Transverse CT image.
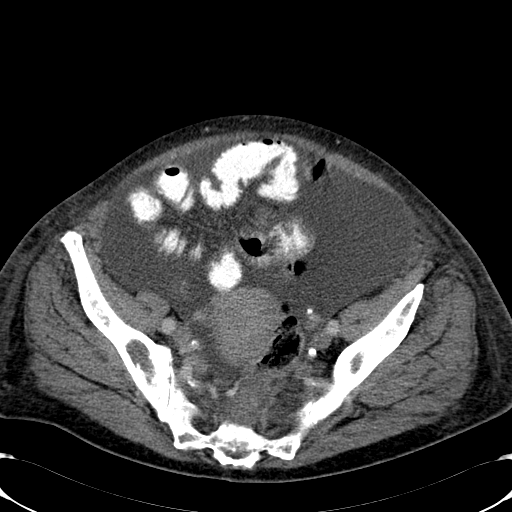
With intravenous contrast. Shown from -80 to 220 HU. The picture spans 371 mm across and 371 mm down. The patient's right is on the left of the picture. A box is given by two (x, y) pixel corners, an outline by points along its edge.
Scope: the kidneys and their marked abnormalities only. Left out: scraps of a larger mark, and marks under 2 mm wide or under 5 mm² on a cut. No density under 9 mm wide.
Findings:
The slice lies below the level of the kidneys, by roughly 9 cm; no kidney tissue is cut.